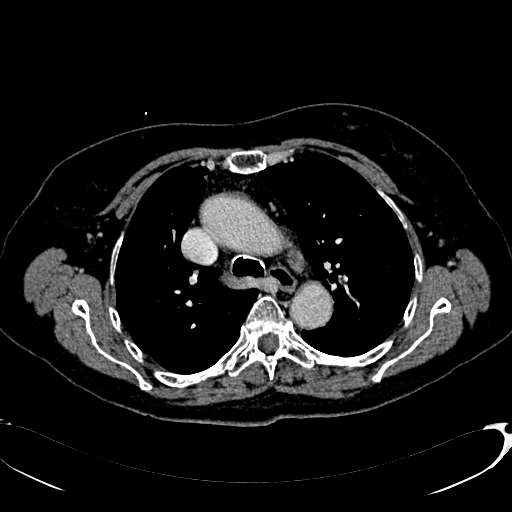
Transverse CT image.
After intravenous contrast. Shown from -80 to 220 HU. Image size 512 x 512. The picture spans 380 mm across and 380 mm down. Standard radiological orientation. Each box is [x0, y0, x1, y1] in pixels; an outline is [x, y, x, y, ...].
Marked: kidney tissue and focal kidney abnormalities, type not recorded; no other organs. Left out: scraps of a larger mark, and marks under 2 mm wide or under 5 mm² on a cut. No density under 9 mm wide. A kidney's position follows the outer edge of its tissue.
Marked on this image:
No kidney is on this slice, which lies about 18 cm above the level of the kidneys.